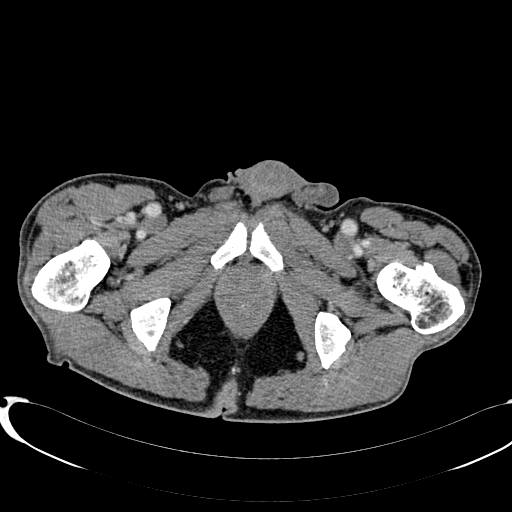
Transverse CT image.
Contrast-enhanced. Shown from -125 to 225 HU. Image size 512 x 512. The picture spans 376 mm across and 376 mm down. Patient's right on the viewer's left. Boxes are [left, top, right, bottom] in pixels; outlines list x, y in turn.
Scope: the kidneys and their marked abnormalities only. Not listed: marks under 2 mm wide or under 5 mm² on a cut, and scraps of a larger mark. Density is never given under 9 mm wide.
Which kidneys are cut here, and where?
The slice lies below the level of the kidneys, by roughly 22 cm; no kidney tissue is cut.
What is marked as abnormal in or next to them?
None.